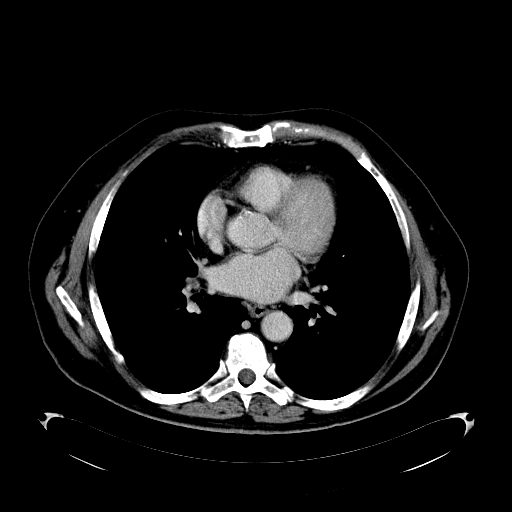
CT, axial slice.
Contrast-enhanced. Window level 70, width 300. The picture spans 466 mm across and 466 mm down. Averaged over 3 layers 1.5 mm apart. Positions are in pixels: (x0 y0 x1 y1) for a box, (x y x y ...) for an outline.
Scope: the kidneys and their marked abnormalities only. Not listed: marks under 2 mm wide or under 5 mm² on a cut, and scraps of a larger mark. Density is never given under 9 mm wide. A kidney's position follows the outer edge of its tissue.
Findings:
The slice lies above the level of the kidneys, by about 15 cm; no kidney tissue is cut.